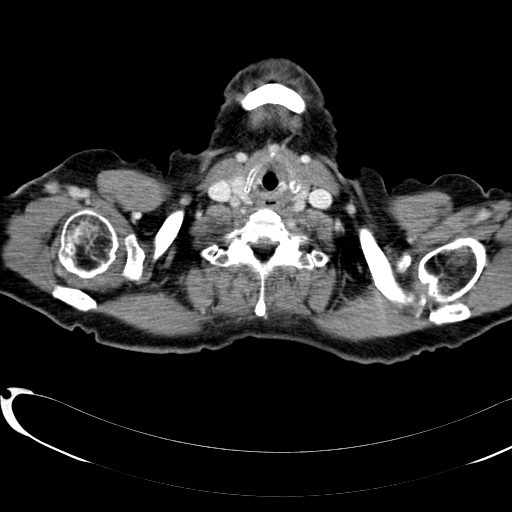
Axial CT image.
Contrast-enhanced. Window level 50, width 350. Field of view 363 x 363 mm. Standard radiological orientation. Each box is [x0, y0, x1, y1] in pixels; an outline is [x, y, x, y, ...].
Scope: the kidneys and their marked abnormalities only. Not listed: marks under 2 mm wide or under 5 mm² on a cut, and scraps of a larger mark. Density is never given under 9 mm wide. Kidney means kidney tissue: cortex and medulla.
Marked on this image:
The slice lies above the level of the kidneys, by about 27 cm; no kidney tissue is cut.